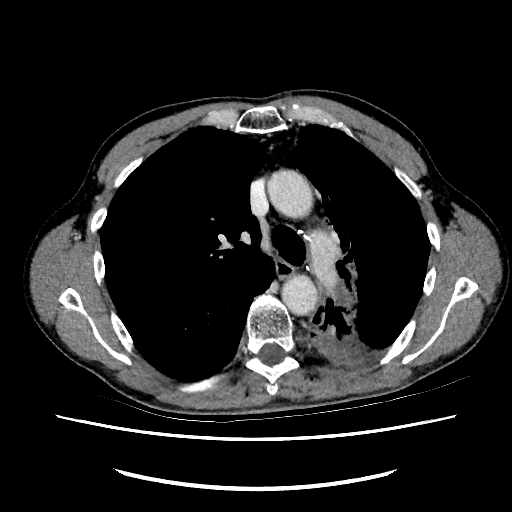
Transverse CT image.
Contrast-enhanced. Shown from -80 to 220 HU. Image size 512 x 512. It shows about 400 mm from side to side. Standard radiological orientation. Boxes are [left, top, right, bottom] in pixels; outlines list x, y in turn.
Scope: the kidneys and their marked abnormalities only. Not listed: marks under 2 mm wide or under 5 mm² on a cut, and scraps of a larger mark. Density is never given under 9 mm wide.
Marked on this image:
The slice lies above the level of the kidneys, by roughly 18 cm; no kidney tissue is cut.